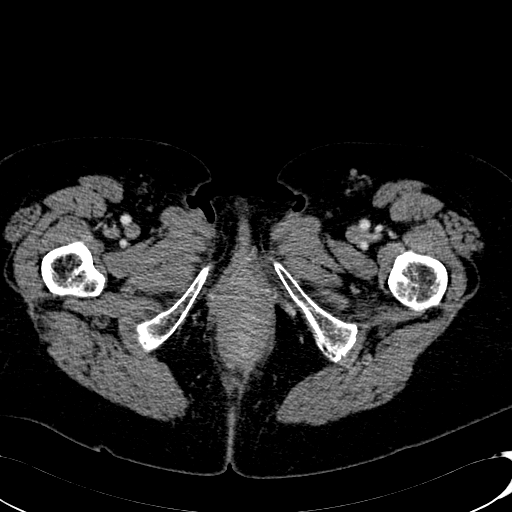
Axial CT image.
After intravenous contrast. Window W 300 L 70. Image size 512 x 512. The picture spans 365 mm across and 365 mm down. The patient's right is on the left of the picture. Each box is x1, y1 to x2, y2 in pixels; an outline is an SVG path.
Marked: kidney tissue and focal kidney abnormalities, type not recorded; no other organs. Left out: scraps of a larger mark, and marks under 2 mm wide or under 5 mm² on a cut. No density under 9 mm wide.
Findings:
This slice is roughly 19 cm below the level of the kidneys and shows no kidney.